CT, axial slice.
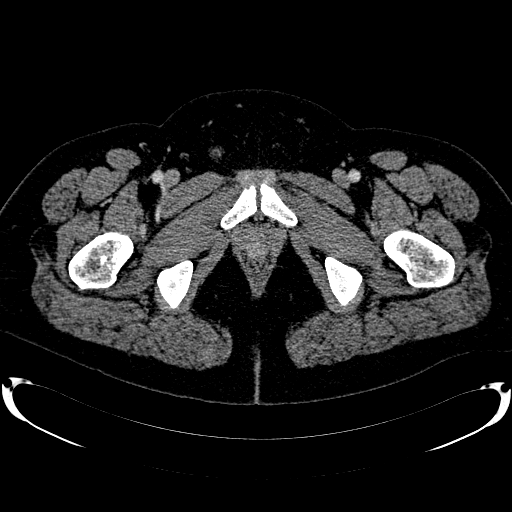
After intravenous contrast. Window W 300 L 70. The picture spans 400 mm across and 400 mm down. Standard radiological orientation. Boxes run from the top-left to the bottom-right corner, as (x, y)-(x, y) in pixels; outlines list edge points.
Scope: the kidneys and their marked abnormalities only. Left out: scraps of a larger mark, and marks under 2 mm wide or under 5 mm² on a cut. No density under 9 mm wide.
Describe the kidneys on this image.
No kidney is on this slice, which lies about 23 cm below the level of the kidneys.